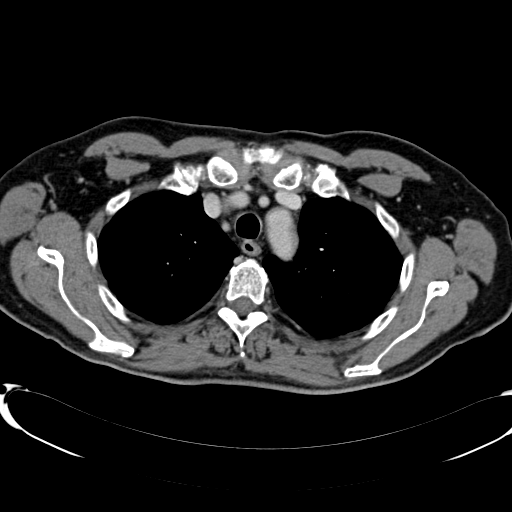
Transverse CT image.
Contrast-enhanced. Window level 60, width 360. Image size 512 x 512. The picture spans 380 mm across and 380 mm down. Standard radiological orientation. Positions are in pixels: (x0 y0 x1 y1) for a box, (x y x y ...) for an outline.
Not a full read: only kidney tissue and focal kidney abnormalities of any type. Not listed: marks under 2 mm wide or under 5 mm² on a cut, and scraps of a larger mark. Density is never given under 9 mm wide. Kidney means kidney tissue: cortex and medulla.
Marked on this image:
The slice lies above the level of the kidney, by about 27 cm; no kidney tissue is cut.